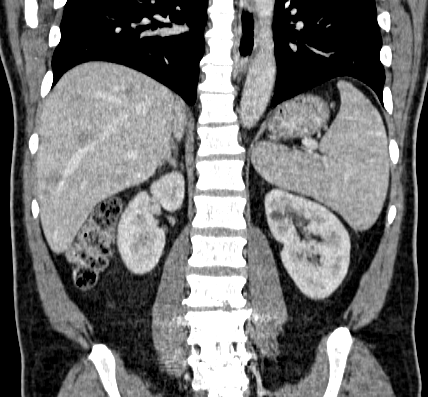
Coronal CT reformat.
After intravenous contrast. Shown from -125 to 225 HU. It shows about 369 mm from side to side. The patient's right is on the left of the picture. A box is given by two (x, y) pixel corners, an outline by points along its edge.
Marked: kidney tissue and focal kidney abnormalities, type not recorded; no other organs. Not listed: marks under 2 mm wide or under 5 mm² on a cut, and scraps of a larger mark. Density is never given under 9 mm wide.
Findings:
The right renal parenchyma is at (114, 170)-(186, 277). The left renal parenchyma is at (263, 188)-(353, 302).
12 by 10 mm lesion of the left kidney, medial upper pole, at (268, 210)-(284, 222).
The right kidney shows no marked lesion here.